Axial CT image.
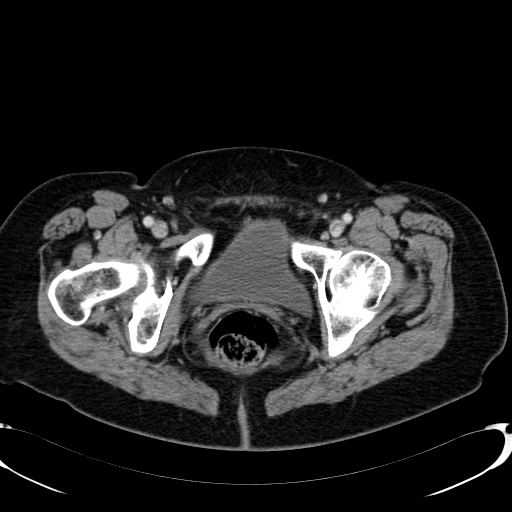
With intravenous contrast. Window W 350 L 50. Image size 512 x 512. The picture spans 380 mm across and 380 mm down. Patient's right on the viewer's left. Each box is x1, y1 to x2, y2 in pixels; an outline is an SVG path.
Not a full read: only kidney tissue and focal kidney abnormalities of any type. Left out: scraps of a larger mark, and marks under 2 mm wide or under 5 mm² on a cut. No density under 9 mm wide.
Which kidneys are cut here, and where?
This slice is roughly 17 cm below the level of the kidneys and shows no kidney.
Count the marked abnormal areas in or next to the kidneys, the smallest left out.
None.